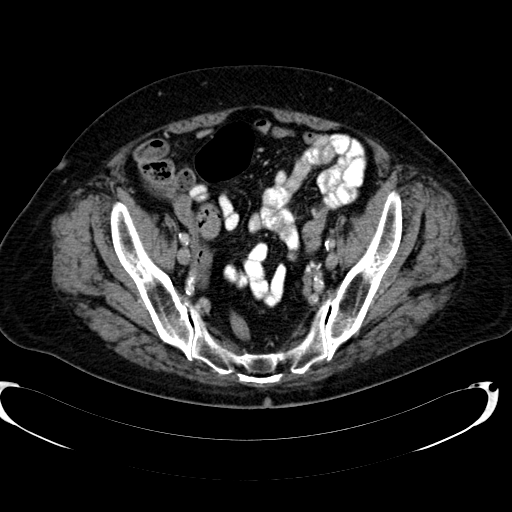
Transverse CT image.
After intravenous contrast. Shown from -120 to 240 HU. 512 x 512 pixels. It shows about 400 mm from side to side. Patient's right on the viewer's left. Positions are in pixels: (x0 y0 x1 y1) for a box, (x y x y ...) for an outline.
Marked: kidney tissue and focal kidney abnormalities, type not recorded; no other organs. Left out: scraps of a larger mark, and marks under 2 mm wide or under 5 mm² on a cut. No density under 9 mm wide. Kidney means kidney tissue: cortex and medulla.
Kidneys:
No kidney is on this slice, which lies about 8 cm below the level of the kidneys.